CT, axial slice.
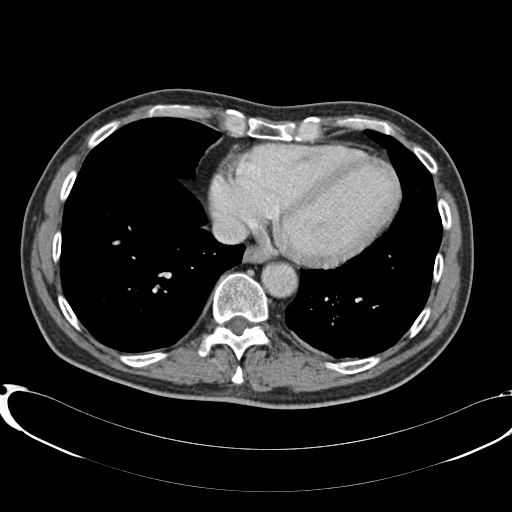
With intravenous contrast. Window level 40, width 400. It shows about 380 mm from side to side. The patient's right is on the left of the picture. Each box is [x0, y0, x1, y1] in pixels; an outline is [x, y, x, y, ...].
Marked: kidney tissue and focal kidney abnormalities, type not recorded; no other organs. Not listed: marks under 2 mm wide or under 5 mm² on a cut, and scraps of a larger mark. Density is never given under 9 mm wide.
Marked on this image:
This slice is about 11 cm above the level of the kidney and shows no kidney.